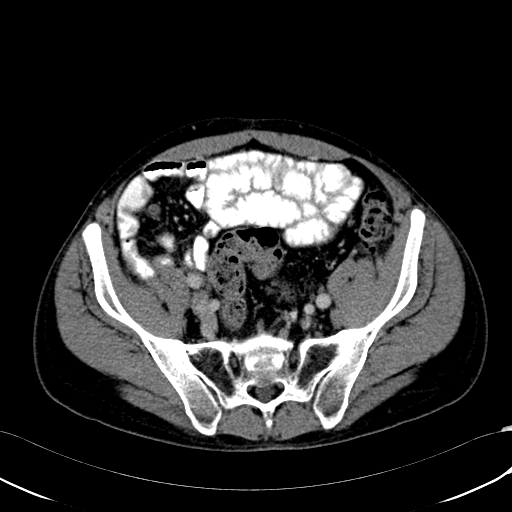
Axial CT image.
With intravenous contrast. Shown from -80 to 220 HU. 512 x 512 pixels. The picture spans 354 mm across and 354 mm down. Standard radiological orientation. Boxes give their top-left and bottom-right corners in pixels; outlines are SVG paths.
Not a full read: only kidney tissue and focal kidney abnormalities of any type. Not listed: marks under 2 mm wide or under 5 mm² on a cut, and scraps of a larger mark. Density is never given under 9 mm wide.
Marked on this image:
No kidney is on this slice, which lies about 8 cm below the level of the kidneys.